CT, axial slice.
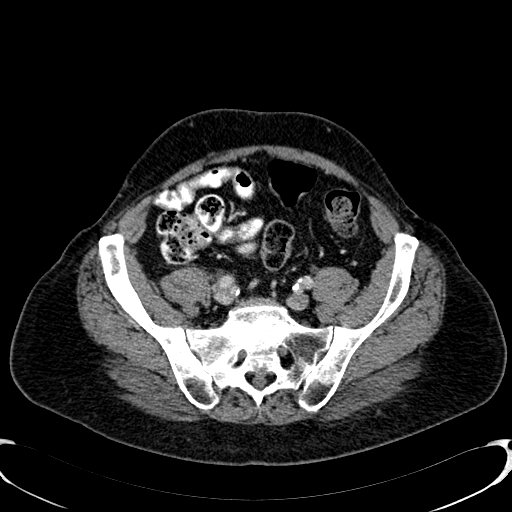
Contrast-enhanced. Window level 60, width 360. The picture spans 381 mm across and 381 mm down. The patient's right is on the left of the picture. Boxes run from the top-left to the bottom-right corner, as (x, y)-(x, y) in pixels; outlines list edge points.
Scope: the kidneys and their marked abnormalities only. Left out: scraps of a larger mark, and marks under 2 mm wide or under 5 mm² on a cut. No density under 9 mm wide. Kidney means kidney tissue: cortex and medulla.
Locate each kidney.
No kidney is on this slice, which lies about 9 cm below the level of the kidneys.
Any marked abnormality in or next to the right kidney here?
No.
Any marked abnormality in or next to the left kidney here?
No.